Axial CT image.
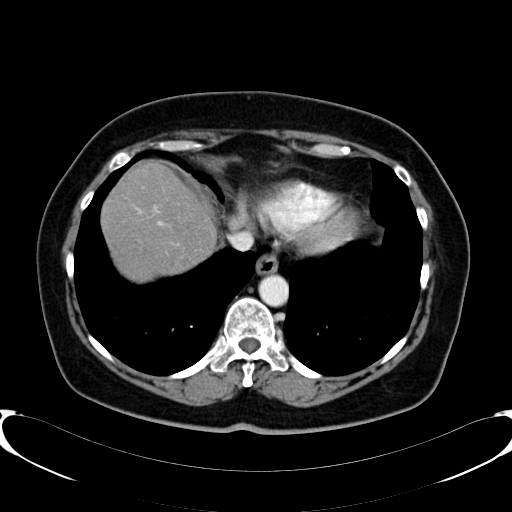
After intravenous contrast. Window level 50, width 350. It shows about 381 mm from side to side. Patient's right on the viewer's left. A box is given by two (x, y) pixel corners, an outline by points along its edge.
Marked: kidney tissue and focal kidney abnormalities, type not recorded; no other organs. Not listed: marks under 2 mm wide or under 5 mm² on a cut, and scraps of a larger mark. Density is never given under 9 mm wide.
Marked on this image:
The slice lies above the level of the kidneys, by roughly 6 cm; no kidney tissue is cut.